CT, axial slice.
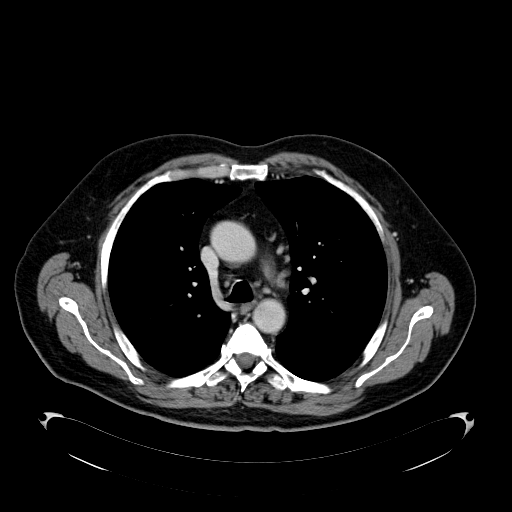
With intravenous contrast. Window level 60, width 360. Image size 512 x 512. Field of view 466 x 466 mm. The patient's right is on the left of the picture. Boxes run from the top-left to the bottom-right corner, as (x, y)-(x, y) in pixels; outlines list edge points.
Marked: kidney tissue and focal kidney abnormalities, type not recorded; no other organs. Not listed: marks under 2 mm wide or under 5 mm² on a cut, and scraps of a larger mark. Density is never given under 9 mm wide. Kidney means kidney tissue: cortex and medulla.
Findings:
No kidney is on this slice, which lies about 22 cm above the level of the kidneys.